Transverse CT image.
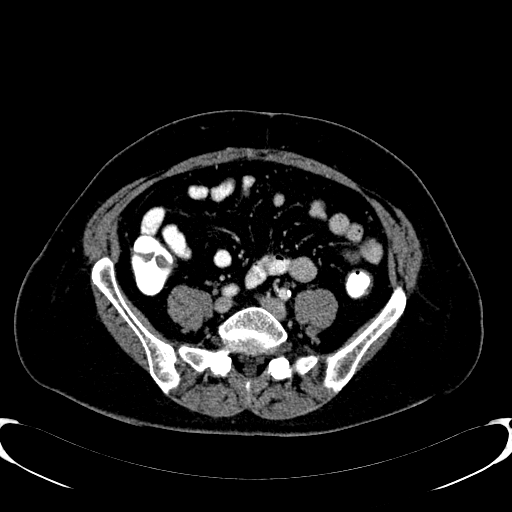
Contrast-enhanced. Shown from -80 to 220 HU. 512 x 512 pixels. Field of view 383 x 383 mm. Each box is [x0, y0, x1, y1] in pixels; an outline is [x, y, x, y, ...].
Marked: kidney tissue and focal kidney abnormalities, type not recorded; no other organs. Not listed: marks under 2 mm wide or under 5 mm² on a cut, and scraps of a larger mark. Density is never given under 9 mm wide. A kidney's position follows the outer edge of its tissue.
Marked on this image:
No kidney is on this slice, which lies roughly 4 cm below the level of the kidneys.